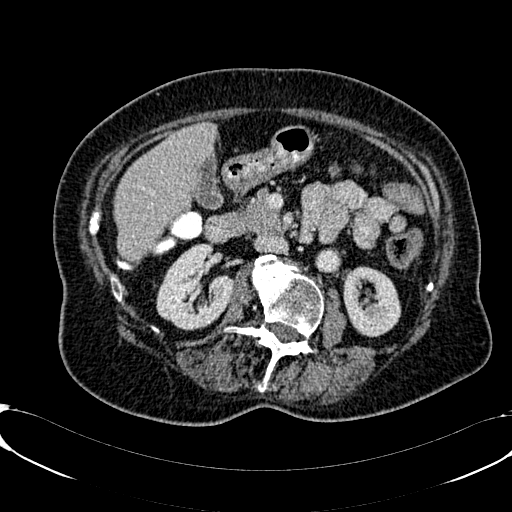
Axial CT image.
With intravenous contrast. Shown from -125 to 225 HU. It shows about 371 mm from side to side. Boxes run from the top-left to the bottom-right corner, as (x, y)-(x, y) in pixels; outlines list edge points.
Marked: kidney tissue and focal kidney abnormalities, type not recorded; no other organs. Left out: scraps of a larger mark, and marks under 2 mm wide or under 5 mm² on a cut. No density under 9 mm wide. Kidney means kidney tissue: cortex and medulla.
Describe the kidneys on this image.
Right kidney tissue: (154, 241)-(234, 332). The left renal parenchyma is at (342, 265)-(403, 339).
No focal abnormality is marked in either kidney on this image.